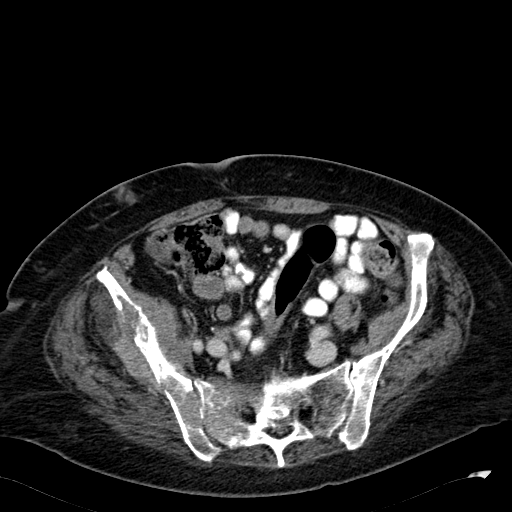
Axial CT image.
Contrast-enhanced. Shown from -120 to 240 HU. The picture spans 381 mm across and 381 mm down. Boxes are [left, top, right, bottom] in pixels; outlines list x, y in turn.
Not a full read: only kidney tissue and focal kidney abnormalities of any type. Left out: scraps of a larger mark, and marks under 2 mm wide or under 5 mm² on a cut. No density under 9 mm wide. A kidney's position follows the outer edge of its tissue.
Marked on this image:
No kidney is on this slice, which lies about 6 cm below the level of the kidneys.